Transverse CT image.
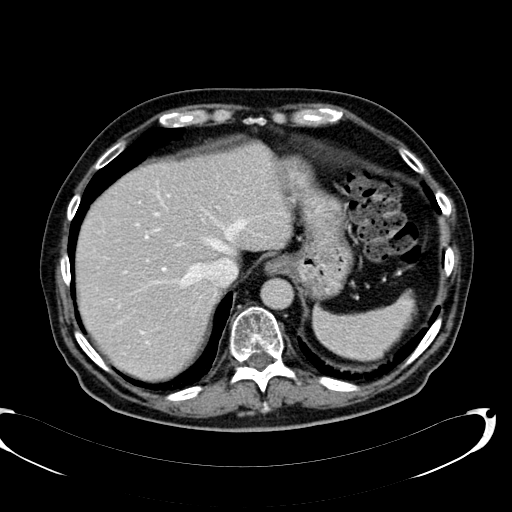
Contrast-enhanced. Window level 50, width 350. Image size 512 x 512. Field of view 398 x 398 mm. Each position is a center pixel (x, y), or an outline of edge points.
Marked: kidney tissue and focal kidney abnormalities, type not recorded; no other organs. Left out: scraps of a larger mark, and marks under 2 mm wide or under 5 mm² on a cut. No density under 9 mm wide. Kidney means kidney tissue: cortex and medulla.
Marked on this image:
No kidney is on this slice, which lies roughly 5 cm above the level of the kidneys.